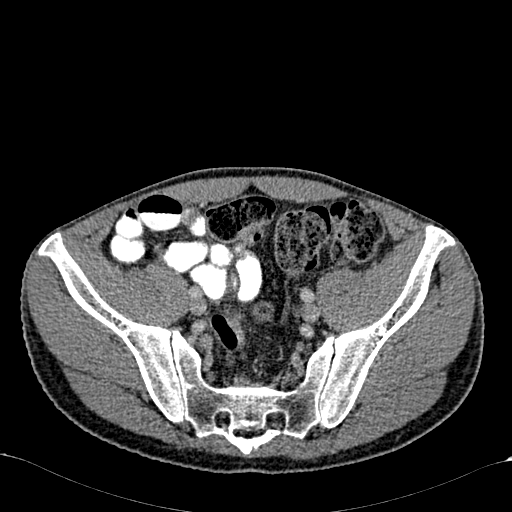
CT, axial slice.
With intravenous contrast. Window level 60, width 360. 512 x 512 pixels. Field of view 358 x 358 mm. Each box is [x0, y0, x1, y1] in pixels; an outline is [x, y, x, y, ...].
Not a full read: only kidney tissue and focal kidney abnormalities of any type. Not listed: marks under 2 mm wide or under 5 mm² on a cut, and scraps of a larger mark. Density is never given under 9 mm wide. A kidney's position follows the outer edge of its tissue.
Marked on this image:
The slice lies below the level of the kidney, by roughly 9 cm; no kidney tissue is cut.